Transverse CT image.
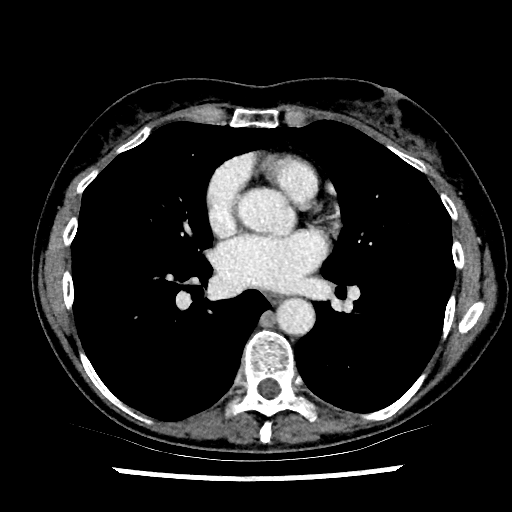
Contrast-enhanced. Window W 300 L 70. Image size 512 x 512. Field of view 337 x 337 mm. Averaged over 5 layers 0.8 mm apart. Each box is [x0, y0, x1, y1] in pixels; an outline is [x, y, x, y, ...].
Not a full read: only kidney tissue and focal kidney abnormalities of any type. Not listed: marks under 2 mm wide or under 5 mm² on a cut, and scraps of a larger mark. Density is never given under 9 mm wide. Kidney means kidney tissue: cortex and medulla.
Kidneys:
The slice lies above the level of the kidneys, by roughly 12 cm; no kidney tissue is cut.